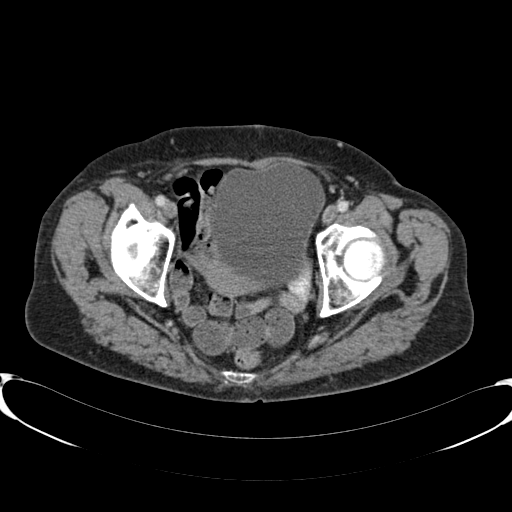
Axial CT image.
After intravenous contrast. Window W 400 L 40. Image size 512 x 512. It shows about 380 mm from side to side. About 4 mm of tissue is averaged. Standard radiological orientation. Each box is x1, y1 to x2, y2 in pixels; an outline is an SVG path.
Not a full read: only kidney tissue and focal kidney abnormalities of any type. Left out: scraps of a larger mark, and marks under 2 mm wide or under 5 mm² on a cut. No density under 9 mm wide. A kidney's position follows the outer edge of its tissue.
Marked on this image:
The slice lies below the level of the kidney, by roughly 11 cm; no kidney tissue is cut.